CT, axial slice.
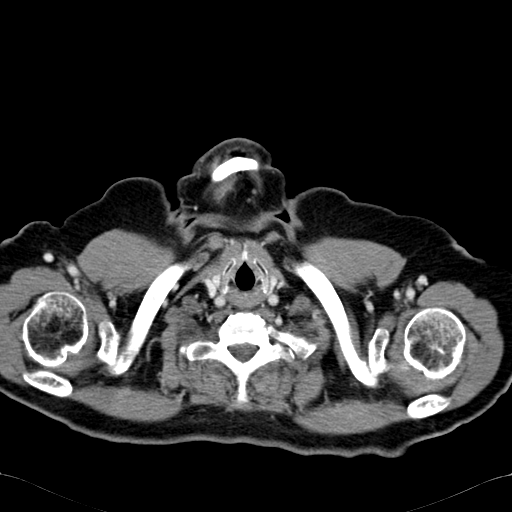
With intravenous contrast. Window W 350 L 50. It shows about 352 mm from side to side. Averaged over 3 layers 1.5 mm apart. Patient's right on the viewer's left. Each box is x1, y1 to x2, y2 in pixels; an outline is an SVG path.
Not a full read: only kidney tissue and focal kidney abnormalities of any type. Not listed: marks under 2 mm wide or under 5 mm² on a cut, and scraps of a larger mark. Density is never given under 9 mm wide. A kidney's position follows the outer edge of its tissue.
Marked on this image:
This slice is roughly 27 cm above the level of the kidney and shows no kidney.